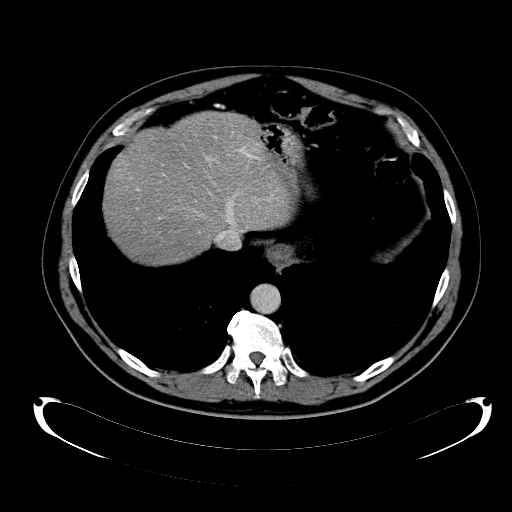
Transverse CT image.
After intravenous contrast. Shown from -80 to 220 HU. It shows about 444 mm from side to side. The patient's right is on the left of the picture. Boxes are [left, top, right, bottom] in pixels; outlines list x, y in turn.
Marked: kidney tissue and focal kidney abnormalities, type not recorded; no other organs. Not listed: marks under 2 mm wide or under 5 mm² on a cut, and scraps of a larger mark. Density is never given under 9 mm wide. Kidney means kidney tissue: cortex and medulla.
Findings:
This slice is roughly 6 cm above the level of the kidneys and shows no kidney.